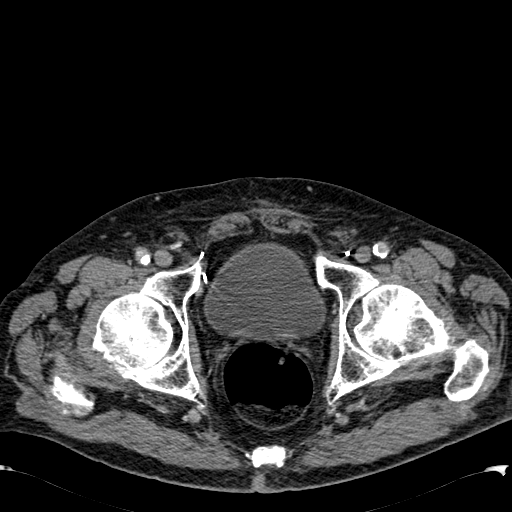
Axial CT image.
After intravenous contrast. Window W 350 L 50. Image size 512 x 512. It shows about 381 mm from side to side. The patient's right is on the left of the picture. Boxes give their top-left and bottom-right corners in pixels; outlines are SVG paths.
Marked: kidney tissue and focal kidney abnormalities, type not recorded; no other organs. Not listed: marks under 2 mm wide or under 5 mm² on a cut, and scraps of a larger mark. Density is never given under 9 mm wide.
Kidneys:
This slice is roughly 18 cm below the level of the kidneys and shows no kidney.